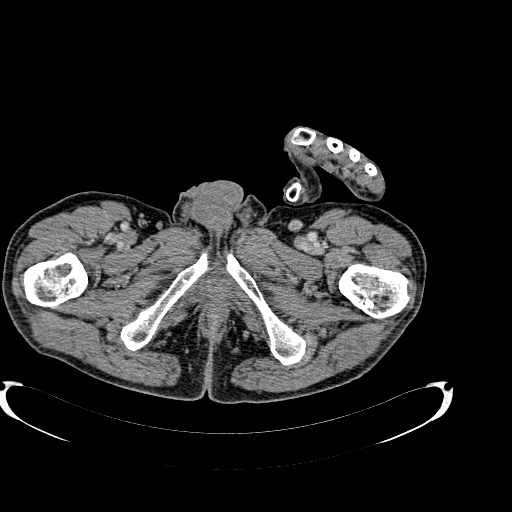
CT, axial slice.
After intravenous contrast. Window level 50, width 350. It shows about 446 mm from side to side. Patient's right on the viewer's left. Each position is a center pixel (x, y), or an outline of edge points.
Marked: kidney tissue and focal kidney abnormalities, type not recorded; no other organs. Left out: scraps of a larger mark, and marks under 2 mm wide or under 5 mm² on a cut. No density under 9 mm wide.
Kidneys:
This slice is about 21 cm below the level of the kidneys and shows no kidney.